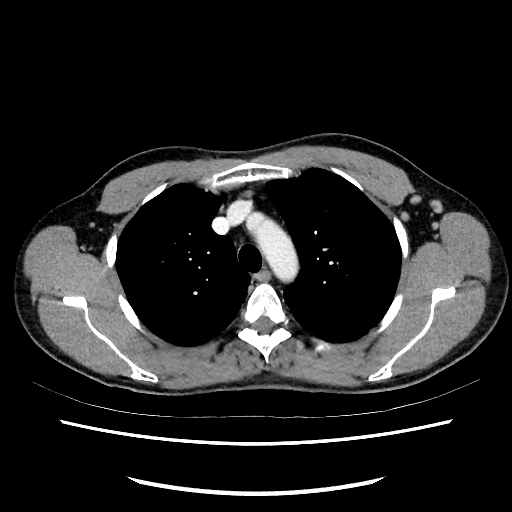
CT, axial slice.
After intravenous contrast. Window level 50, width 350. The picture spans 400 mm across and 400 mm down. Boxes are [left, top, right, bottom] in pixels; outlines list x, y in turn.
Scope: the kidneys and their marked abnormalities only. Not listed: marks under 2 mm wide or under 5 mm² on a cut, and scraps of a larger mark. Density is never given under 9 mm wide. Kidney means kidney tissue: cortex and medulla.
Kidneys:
This slice is about 22 cm above the level of the kidneys and shows no kidney.